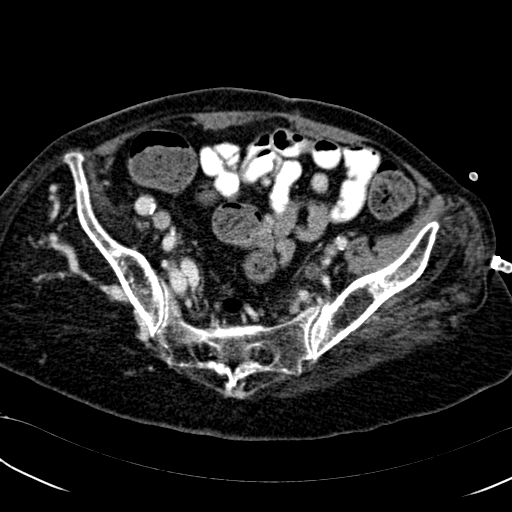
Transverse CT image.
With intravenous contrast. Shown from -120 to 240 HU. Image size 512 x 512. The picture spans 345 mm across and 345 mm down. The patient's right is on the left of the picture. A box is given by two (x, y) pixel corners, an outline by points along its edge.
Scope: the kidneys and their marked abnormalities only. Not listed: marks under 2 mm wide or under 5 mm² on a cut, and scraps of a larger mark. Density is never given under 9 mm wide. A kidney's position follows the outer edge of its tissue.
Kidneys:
No kidney is on this slice, which lies roughly 12 cm below the level of the kidney.